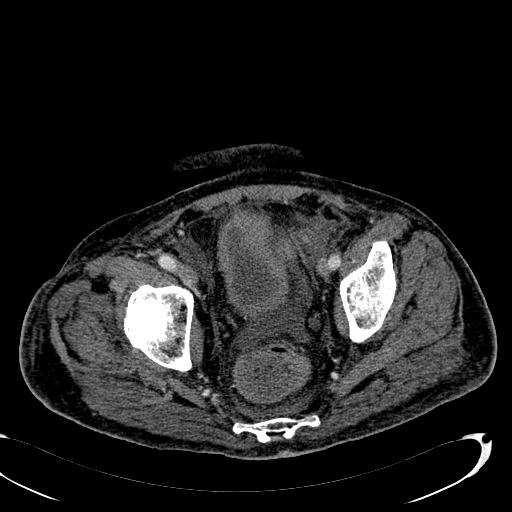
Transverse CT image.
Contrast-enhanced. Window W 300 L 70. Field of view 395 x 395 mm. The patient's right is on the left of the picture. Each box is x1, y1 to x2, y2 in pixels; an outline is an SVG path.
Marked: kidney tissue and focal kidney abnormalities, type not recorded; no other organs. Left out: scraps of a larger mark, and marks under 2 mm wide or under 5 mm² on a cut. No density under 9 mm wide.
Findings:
The slice lies below the level of the kidneys, by about 9 cm; no kidney tissue is cut.